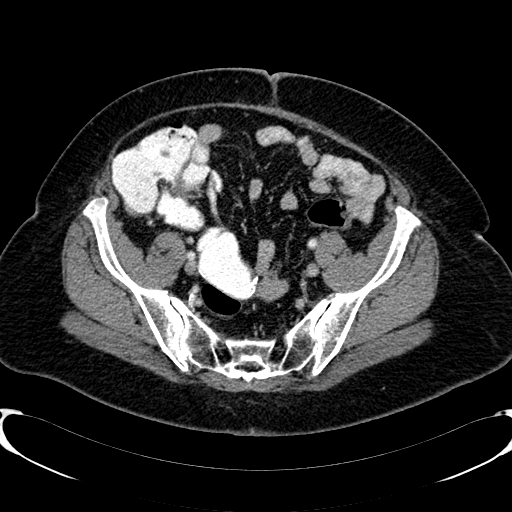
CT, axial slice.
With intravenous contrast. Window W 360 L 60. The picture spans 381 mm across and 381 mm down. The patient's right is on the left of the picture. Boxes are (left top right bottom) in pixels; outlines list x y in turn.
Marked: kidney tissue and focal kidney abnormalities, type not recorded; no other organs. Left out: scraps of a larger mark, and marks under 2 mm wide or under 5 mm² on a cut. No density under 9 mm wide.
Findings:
No kidney is on this slice, which lies about 9 cm below the level of the kidneys.